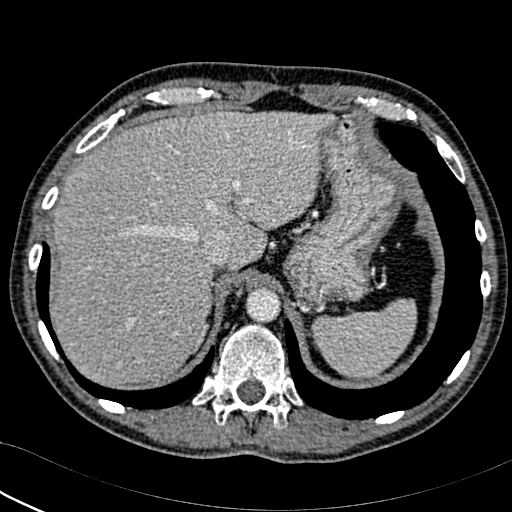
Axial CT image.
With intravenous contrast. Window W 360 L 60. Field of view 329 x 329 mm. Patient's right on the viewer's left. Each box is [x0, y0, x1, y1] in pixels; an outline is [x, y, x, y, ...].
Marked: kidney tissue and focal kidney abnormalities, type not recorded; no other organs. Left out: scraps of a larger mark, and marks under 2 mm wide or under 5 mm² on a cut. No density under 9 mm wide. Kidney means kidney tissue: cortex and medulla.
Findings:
The slice lies above the level of the kidney, by less than 3 cm; no kidney tissue is cut.